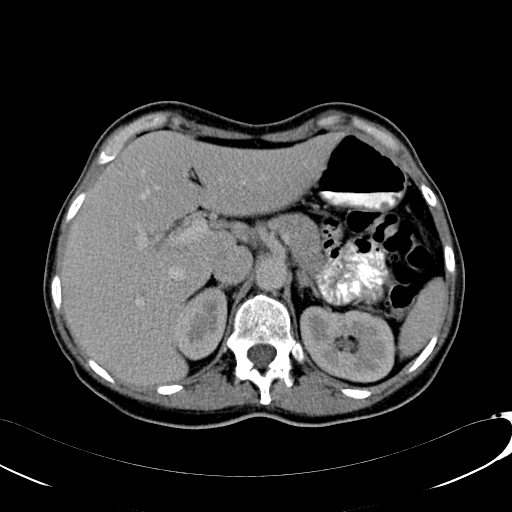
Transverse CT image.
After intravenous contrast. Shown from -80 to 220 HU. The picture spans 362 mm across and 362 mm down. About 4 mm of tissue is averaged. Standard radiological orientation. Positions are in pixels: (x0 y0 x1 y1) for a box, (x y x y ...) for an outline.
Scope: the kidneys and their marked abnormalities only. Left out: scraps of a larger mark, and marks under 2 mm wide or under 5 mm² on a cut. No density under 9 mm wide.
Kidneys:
Right kidney (173 286 230 362), at the level of its upper pole. Left kidney tissue: (298 305 397 385).
No focal abnormality is marked in either kidney on this image.